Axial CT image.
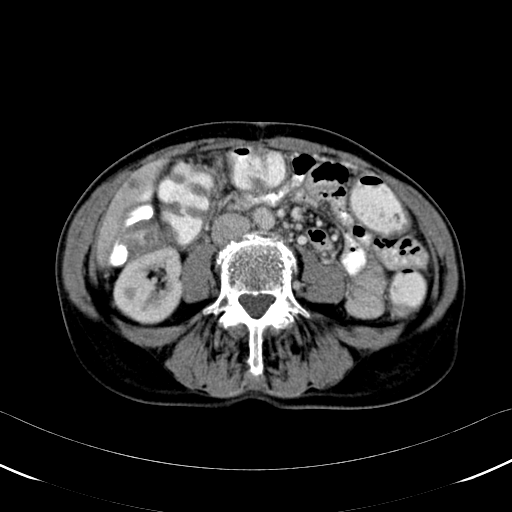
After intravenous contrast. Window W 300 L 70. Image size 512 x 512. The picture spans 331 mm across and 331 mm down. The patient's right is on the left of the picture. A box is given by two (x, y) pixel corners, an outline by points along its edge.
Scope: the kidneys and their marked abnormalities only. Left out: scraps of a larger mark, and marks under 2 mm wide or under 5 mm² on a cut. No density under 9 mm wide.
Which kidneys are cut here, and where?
Right kidney tissue: outline (166, 247) (173, 247) (174, 249) (176, 249) (176, 251) (179, 254) (179, 260) (181, 261) (181, 275) (179, 276) (179, 281) (181, 282) (181, 297) (179, 298) (178, 305) (175, 307) (172, 314) (166, 319) (162, 320) (161, 322) (144, 323) (140, 320) (133, 319) (132, 317) (125, 314) (114, 303) (114, 285) (116, 284) (116, 280) (118, 279) (119, 274) (124, 270) (125, 266) (130, 261) (134, 260) (138, 255) (150, 253) (152, 251). The left kidney ends at about this level.
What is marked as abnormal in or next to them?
None to list on this cut.